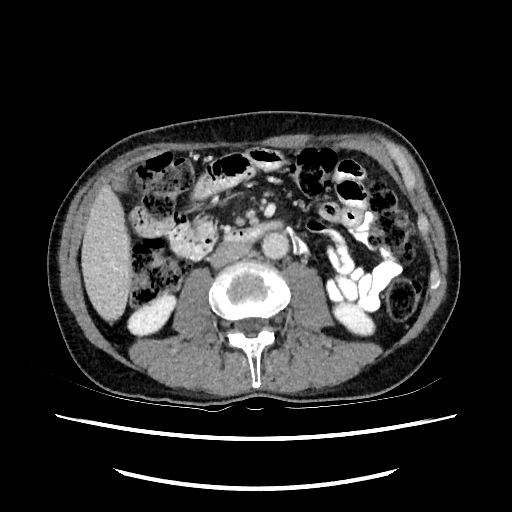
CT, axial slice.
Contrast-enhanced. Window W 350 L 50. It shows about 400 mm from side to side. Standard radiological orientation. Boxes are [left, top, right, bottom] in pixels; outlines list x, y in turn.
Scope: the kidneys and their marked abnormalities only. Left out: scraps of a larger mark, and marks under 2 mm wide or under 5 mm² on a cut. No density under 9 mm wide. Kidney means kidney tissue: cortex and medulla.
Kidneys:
The right renal parenchyma is at [126, 294, 179, 338]; the slice crosses its lower pole. Left kidney tissue: [333, 303, 375, 336], cut through its lower pole.
No abnormality is recorded in either kidney on this cut.